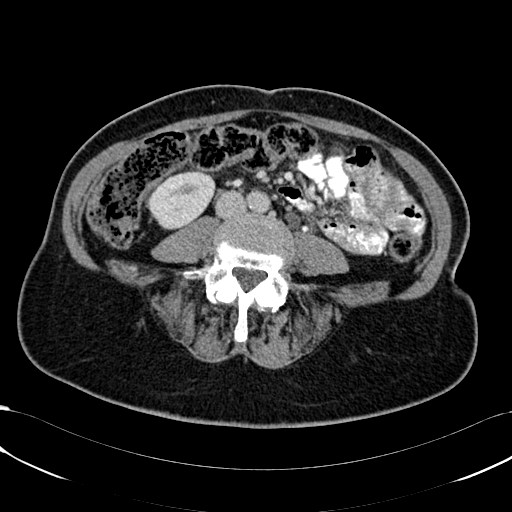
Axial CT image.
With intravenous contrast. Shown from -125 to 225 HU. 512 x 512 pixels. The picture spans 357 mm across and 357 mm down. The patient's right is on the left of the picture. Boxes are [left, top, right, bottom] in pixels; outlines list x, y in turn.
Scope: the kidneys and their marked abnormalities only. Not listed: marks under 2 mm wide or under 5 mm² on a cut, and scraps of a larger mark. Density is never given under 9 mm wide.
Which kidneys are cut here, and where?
Right kidney [149, 170, 217, 229]; the slice crosses its lower pole. No left kidney on this image.
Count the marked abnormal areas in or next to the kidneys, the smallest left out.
None.
No focal abnormality is marked in the right kidney on this image.